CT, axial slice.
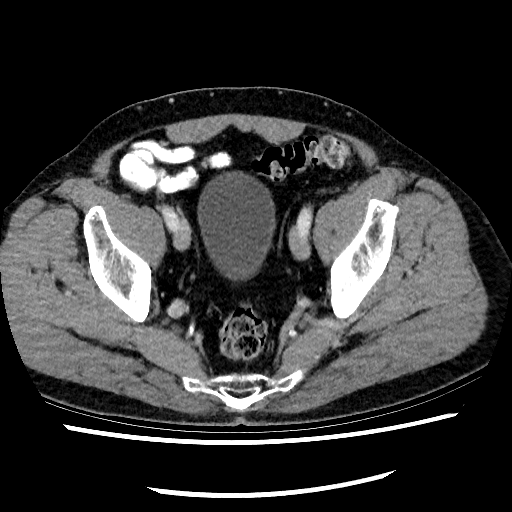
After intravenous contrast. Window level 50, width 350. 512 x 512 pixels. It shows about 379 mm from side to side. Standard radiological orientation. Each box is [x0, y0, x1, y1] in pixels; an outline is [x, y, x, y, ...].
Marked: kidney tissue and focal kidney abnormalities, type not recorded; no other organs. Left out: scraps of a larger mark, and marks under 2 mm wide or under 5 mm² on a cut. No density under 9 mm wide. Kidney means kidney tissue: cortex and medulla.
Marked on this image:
No kidney is on this slice, which lies roughly 14 cm below the level of the kidneys.